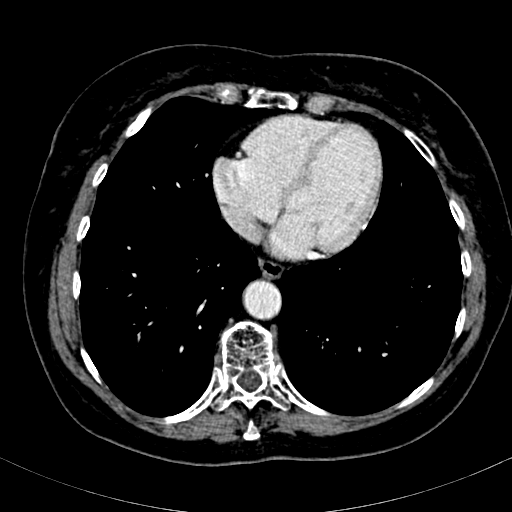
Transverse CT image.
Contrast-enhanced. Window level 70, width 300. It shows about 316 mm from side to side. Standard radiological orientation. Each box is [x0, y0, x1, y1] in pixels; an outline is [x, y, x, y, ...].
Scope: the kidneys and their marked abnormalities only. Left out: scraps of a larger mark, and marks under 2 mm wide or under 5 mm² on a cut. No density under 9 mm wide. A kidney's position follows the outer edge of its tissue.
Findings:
No kidney is on this slice, which lies about 3 cm above the level of the kidneys.